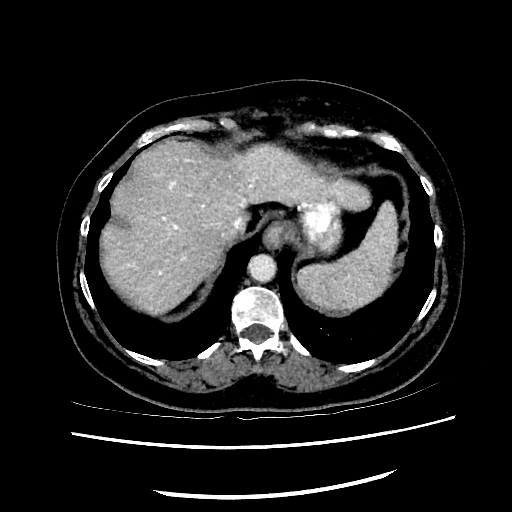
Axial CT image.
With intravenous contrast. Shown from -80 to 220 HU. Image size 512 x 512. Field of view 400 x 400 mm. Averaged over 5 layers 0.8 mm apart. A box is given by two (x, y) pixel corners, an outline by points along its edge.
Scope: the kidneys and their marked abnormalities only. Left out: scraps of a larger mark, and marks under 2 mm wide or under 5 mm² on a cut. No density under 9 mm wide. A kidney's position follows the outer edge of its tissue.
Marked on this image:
This slice is less than 3 cm above the level of the kidneys and shows no kidney.